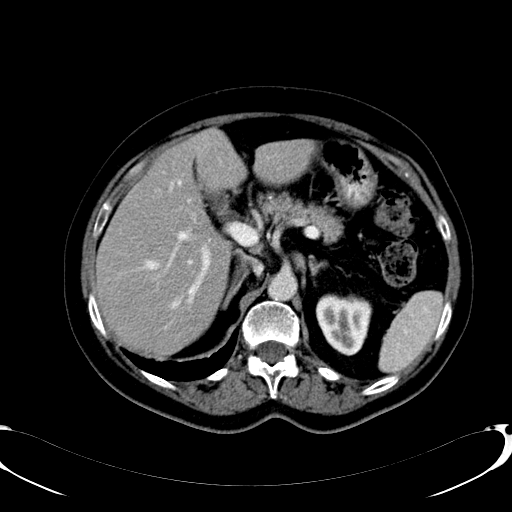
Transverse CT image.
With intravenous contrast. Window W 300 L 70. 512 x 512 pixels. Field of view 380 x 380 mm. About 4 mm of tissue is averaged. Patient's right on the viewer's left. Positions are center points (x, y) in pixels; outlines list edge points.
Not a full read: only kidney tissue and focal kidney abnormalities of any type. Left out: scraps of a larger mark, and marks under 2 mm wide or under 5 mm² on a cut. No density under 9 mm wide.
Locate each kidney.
The right kidney is not seen on this cut. Left kidney tissue: outline (327, 295) (337, 296) (338, 298) (342, 299) (356, 298) (364, 300) (371, 307) (371, 318) (369, 319) (369, 325) (368, 330) (366, 331) (365, 340) (362, 343) (361, 349) (353, 355) (346, 355) (334, 349) (327, 342) (325, 335) (323, 334) (321, 327) (319, 326) (316, 315) (316, 308) (319, 300) (323, 296); the slice crosses its upper pole.
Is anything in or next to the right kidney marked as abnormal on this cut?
No.
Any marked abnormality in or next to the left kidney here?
No. No focal abnormality is marked in the left kidney on this image.